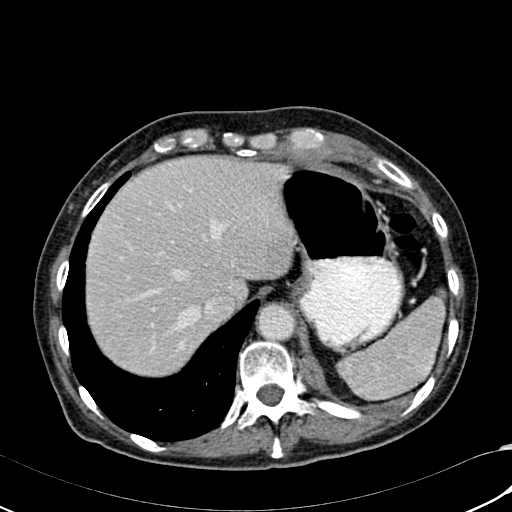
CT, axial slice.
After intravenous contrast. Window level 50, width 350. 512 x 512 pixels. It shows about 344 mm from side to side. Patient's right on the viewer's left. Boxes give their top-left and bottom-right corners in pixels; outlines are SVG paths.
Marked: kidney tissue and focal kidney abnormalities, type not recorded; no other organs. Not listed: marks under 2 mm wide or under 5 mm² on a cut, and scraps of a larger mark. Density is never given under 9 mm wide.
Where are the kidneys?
No kidney is on this slice, which lies roughly 3 cm above the level of the kidneys.
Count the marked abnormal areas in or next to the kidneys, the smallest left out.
None.